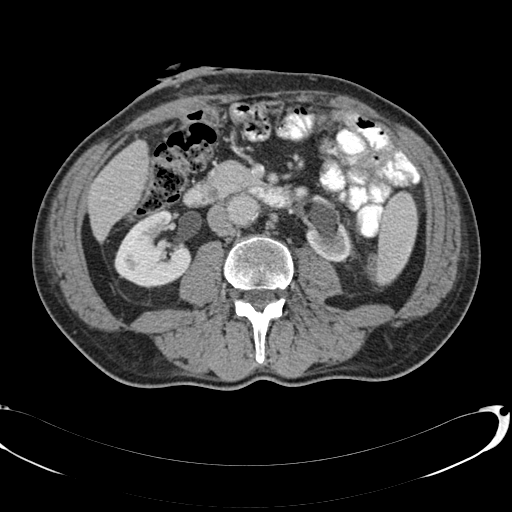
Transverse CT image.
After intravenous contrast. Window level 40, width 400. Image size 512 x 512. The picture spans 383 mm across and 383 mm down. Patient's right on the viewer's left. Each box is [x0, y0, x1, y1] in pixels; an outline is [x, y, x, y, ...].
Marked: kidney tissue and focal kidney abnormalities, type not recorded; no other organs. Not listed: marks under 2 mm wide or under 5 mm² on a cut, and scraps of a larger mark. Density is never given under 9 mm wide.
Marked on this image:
Right kidney tissue: outline [155, 211, 167, 211, 171, 215, 170, 223, 168, 224, 166, 229, 155, 239, 154, 243, 154, 244, 157, 247, 160, 247, 163, 250, 162, 260, 167, 261, 171, 257, 171, 254, 174, 252, 175, 249, 182, 246, 190, 251, 190, 265, 180, 277, 175, 279, 174, 281, 169, 282, 167, 285, 152, 287, 135, 285, 133, 282, 128, 281, 127, 279, 122, 277, 116, 270, 116, 254, 118, 253, 119, 247, 122, 244, 124, 238, 130, 232, 132, 227, 137, 225, 143, 219, 149, 217], cut through its mid portion. Left kidney tissue: outline [338, 222, 345, 227, 346, 231, 349, 234, 351, 249, 350, 254, 343, 260, 331, 261, 320, 256, 310, 246, 307, 241, 306, 232, 309, 228, 314, 227, 323, 235, 330, 236, 336, 231], at the level of its upper pole.
No focal lesion is recorded in either kidney on this cut.